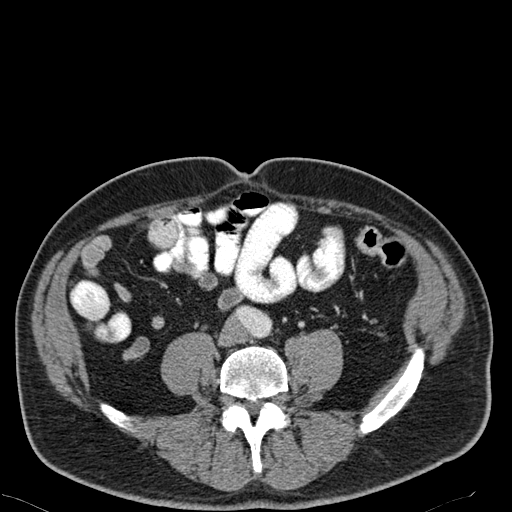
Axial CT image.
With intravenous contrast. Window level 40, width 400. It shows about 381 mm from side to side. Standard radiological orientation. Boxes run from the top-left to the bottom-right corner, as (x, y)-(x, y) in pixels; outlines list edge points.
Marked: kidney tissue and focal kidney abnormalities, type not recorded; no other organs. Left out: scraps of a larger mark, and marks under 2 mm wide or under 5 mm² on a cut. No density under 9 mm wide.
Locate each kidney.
No kidney is on this slice, which lies roughly 5 cm below the level of the kidneys.
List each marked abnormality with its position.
None.